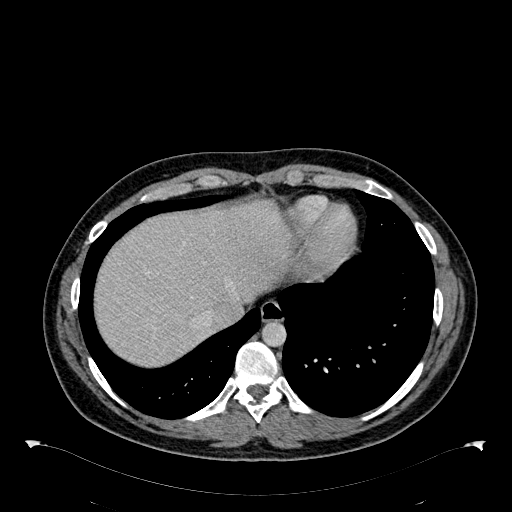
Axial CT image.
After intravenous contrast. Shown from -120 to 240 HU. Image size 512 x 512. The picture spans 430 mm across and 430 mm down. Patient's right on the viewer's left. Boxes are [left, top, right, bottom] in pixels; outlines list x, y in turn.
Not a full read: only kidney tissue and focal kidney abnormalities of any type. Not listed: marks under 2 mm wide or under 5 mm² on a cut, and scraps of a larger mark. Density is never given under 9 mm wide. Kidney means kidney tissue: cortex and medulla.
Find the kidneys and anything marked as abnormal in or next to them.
The slice lies above the level of the kidneys, by roughly 6 cm; no kidney tissue is cut.